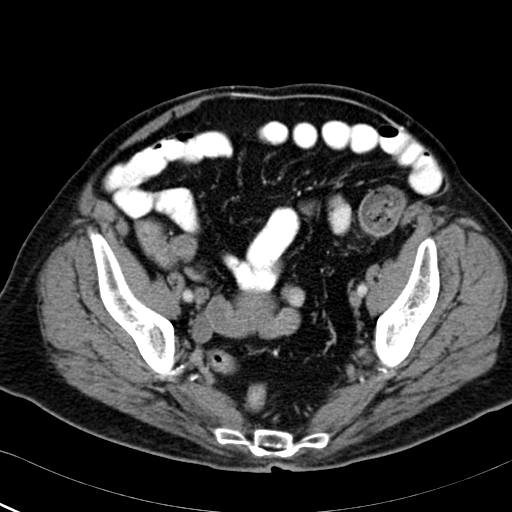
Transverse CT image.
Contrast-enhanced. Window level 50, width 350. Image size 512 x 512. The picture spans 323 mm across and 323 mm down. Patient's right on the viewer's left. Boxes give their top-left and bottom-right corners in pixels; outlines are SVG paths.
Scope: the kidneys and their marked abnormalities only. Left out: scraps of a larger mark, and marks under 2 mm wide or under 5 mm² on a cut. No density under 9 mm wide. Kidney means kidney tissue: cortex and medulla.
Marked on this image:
The slice lies below the level of the kidneys, by about 11 cm; no kidney tissue is cut.